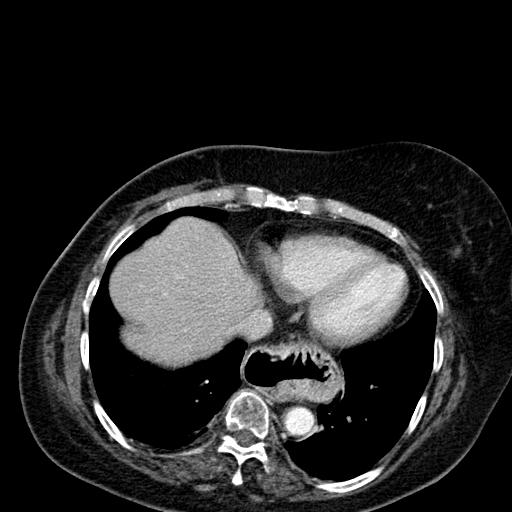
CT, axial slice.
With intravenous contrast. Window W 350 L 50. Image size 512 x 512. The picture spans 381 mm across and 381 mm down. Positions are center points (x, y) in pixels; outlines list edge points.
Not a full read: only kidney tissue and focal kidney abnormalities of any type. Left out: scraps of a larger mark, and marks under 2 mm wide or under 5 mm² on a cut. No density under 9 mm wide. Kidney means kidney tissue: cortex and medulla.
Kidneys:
No kidney is on this slice, which lies roughly 5 cm above the level of the kidneys.